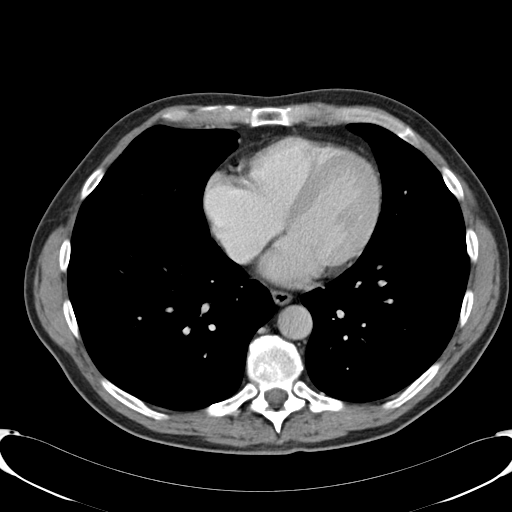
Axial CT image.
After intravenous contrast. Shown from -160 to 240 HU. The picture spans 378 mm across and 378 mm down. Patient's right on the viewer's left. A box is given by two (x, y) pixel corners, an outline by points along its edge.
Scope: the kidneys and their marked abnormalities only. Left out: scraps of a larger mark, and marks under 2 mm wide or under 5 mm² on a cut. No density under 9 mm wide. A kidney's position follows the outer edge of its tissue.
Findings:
No kidney is on this slice, which lies about 9 cm above the level of the kidney.